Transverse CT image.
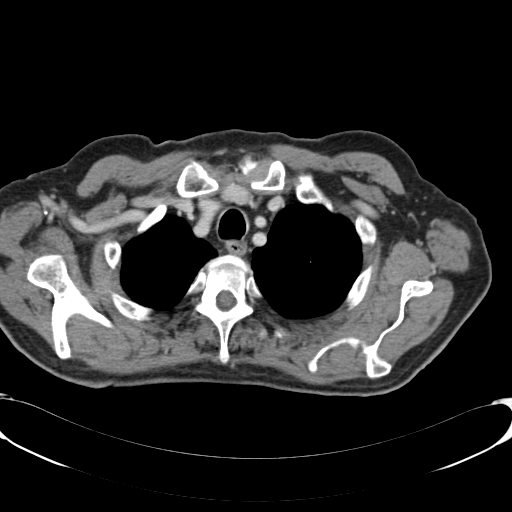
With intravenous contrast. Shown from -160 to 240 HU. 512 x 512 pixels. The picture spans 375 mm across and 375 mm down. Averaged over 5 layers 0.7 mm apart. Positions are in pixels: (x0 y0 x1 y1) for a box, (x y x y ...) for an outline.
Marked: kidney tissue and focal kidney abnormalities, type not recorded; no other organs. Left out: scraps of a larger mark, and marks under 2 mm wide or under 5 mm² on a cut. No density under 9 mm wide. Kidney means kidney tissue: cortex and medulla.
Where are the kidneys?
No kidney is on this slice, which lies about 24 cm above the level of the kidneys.
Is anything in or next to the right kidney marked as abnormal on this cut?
No.
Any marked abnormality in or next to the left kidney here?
No.